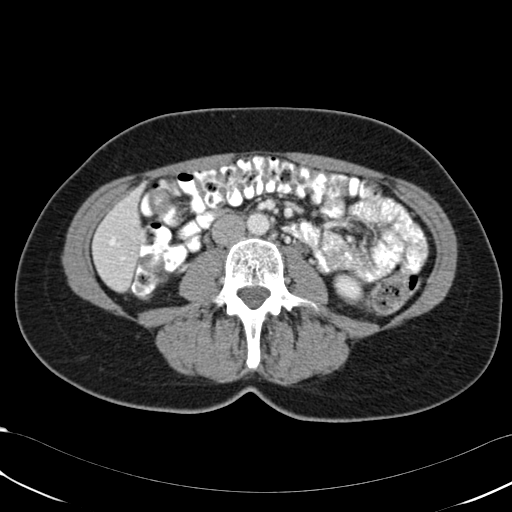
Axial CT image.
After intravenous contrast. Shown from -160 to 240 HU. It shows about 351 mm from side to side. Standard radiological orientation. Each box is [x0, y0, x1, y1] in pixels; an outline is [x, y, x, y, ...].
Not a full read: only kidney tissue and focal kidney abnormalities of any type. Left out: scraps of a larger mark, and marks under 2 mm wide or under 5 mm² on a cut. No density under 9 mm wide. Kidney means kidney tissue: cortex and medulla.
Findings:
This cut lies at the very end of the right kidney. Left kidney tissue: [333, 274, 364, 304]; the slice crosses its lower third.
No focal abnormality is marked in the left kidney on this image.